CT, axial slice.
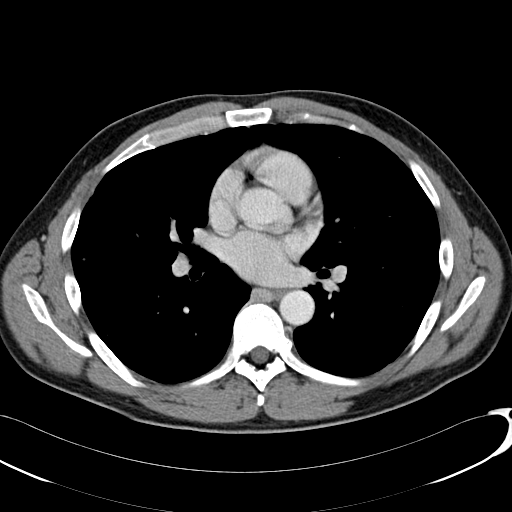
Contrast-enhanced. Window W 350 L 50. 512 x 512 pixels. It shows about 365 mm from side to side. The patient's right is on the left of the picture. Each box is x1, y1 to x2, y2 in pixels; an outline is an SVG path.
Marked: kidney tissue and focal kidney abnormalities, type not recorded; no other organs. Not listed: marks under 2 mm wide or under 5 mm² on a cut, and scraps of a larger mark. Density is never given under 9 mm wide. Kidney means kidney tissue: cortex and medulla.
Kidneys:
No kidney is on this slice, which lies roughly 14 cm above the level of the kidneys.